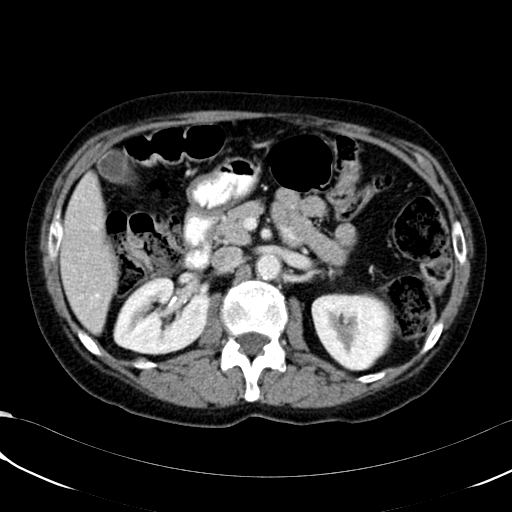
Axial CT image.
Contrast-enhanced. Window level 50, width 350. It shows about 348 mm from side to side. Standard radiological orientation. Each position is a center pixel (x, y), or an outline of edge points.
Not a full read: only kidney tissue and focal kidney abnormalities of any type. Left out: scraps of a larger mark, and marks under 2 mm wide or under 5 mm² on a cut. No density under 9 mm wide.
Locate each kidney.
Right kidney tissue: outline (154, 279) (170, 279) (174, 284) (172, 291) (172, 298) (168, 302) (153, 301) (150, 304) (148, 311) (149, 314) (159, 313) (161, 321) (160, 321) (165, 326) (174, 322) (182, 309) (199, 295) (205, 294) (207, 296) (208, 301) (205, 325) (197, 339) (192, 344) (177, 351) (169, 352) (167, 354) (137, 353) (127, 348) (123, 348) (118, 343) (116, 344) (114, 339) (114, 327) (125, 302) (132, 293) (139, 287), cut through its mid portion. Left kidney tissue: outline (327, 295) (370, 296) (381, 302) (389, 313) (391, 330) (388, 346) (375, 362) (364, 371) (351, 371) (344, 368) (328, 351) (317, 335) (312, 316) (312, 305) (314, 301) (316, 302) (319, 300) (317, 298), at the level of its upper pole.
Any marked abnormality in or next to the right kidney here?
No. No focal abnormality is marked in the right kidney on this image.
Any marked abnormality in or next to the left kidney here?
No. The left kidney shows no marked focal lesion here.